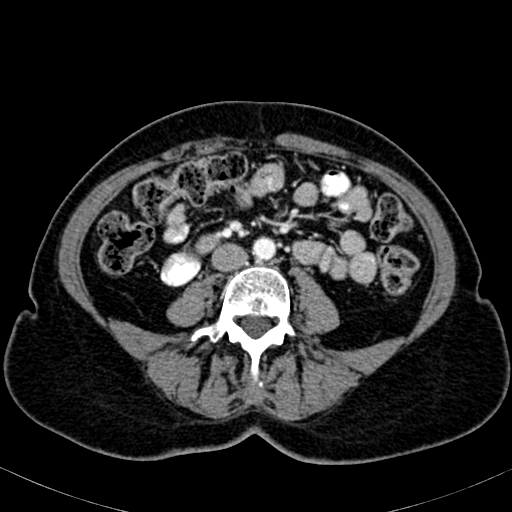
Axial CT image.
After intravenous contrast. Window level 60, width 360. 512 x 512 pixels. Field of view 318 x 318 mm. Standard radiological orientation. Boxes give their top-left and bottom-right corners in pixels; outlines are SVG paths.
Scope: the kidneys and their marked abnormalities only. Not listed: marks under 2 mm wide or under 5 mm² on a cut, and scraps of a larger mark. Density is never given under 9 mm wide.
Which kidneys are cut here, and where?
No kidney is on this slice, which lies about 3 cm below the level of the kidneys.
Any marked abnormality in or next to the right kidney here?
No.
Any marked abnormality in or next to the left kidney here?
No.